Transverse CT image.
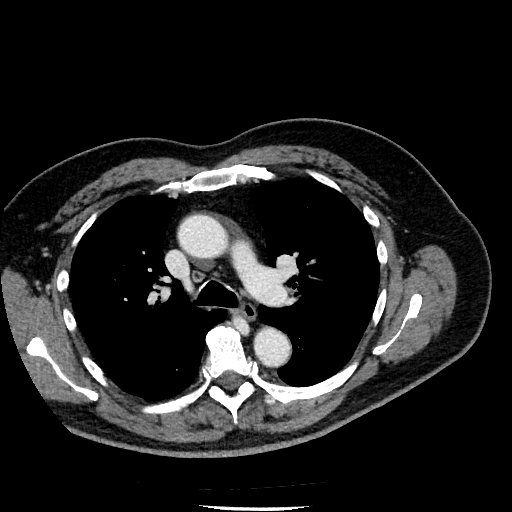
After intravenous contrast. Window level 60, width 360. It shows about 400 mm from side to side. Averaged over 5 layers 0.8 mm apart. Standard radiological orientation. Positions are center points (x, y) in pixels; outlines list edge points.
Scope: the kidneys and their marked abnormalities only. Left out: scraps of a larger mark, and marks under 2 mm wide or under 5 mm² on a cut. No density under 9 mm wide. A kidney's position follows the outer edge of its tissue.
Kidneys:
No kidney is on this slice, which lies roughly 15 cm above the level of the kidney.